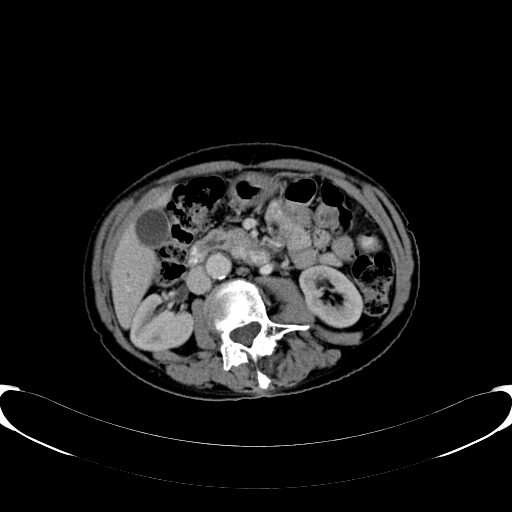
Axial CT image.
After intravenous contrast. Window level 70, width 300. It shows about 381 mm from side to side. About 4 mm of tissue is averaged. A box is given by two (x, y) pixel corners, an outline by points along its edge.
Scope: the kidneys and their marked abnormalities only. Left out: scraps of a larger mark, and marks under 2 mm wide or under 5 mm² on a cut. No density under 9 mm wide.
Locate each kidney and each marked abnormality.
Right kidney tissue: outline (151, 295) (160, 295) (163, 301) (156, 308) (156, 310) (159, 313) (164, 312) (166, 310) (174, 312) (175, 314) (186, 312) (193, 317) (193, 332) (184, 344) (165, 351) (145, 351) (138, 349) (131, 342) (130, 333) (133, 317) (141, 303); the slice crosses its middle third. Left kidney tissue: outline (320, 265) (330, 266) (343, 273) (356, 286) (361, 294) (363, 299) (363, 313) (360, 319) (350, 327) (331, 327) (312, 313) (307, 307) (303, 291) (299, 285) (299, 277) (301, 272) (306, 268).
No abnormality is recorded in either kidney on this cut.